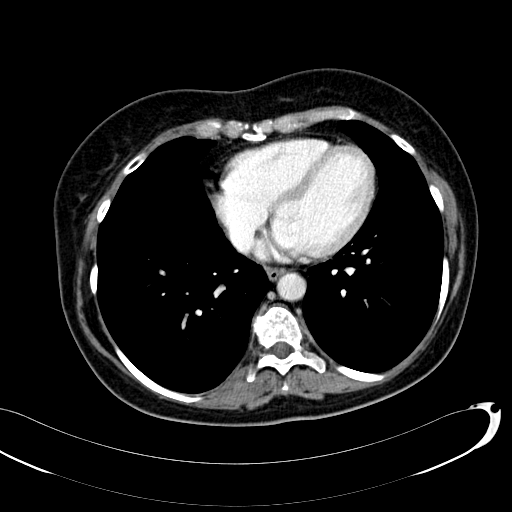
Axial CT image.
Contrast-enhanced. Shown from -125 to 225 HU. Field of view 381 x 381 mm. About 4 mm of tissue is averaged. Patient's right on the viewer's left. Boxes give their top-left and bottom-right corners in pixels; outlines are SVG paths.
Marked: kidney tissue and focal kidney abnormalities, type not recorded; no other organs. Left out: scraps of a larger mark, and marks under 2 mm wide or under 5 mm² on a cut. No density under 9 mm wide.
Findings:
This slice is roughly 10 cm above the level of the kidneys and shows no kidney.